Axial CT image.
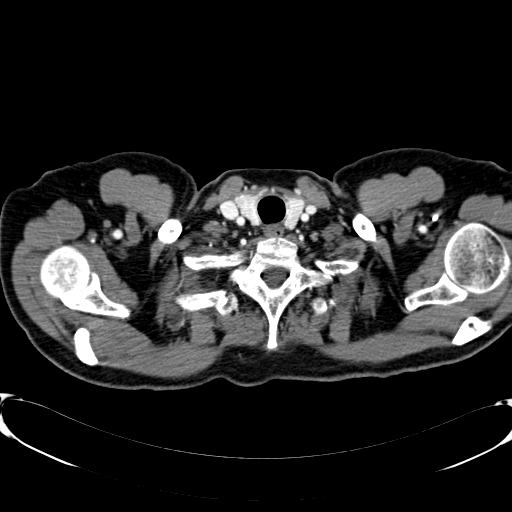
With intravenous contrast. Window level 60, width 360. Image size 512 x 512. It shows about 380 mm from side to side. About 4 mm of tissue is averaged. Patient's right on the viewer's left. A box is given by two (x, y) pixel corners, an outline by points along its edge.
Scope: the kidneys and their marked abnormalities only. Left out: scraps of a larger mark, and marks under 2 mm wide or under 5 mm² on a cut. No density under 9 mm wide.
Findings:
The slice lies above the level of the kidneys, by roughly 30 cm; no kidney tissue is cut.